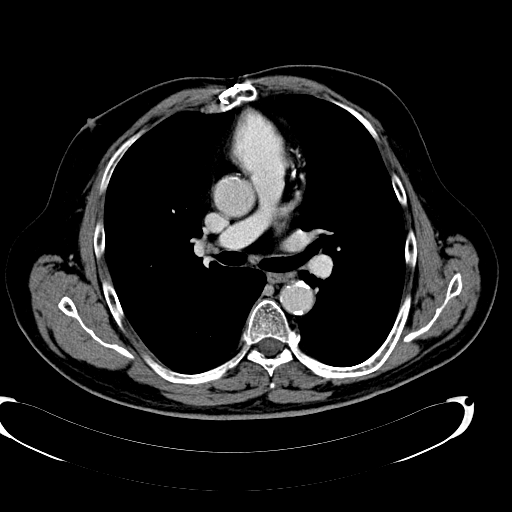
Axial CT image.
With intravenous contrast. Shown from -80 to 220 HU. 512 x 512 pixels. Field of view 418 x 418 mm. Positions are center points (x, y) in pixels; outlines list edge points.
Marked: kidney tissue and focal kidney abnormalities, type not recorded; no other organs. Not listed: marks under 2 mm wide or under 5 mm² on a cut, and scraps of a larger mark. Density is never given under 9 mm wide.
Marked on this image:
The slice lies above the level of the kidneys, by roughly 16 cm; no kidney tissue is cut.